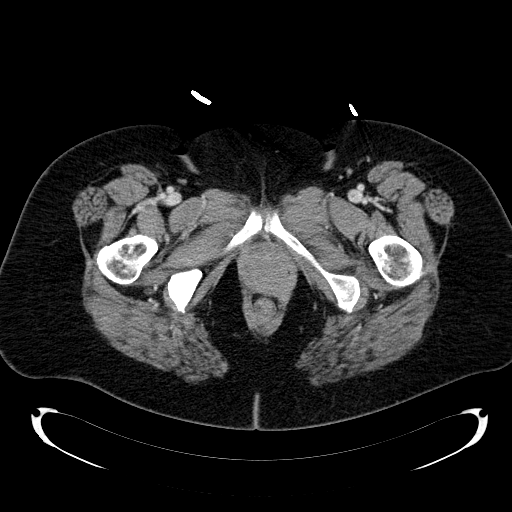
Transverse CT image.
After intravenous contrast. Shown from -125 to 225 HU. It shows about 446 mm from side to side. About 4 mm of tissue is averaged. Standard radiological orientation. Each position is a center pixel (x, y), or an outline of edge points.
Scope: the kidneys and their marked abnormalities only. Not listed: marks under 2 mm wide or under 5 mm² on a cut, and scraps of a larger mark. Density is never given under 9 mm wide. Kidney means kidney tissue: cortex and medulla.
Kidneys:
This slice is roughly 19 cm below the level of the kidneys and shows no kidney.